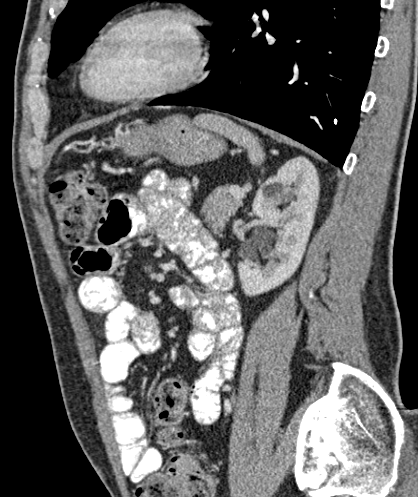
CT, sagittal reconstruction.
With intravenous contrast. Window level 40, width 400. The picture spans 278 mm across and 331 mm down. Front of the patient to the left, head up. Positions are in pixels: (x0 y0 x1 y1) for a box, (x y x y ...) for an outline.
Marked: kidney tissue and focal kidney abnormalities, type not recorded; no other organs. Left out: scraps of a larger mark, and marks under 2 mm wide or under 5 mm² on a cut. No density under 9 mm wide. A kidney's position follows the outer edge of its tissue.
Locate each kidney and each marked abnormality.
Left kidney tissue: outline (297 156 307 157 313 163 319 176 319 198 317 200 316 214 314 217 312 231 309 240 295 273 283 284 261 295 245 295 242 291 241 283 239 281 238 265 240 263 264 263 266 261 266 251 273 243 274 234 280 229 280 224 278 222 264 221 260 217 253 214 254 199 260 188 263 189 264 195 268 198 276 194 282 187 282 186 279 183 274 183 263 187 261 186 262 182 272 177 281 166 293 157).
14 by 9 mm focal lesion of the left kidney, anterior upper pole, at (261 182 283 199).